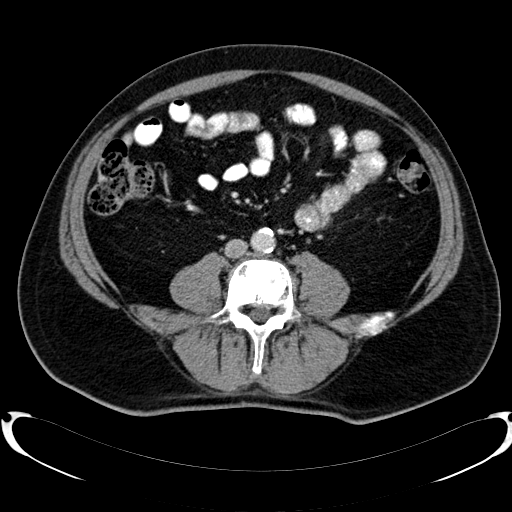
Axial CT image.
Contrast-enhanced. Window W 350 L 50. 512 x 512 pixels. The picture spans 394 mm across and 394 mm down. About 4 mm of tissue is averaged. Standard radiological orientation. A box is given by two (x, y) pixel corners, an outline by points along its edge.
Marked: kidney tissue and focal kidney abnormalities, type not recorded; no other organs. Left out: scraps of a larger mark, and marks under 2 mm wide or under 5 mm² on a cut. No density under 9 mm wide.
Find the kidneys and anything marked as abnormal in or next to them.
No kidney is on this slice, which lies less than 3 cm below the level of the kidneys.